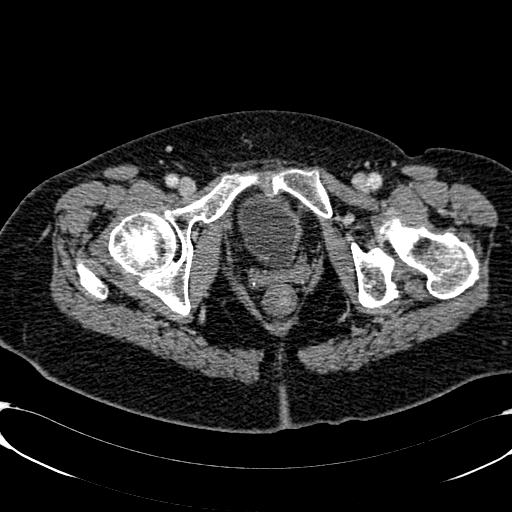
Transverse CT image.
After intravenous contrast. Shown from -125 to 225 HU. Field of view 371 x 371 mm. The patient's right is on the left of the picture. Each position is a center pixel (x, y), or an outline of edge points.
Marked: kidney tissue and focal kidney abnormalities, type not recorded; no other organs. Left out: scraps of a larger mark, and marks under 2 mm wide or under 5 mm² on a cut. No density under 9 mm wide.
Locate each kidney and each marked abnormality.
The slice lies below the level of the kidneys, by roughly 18 cm; no kidney tissue is cut.